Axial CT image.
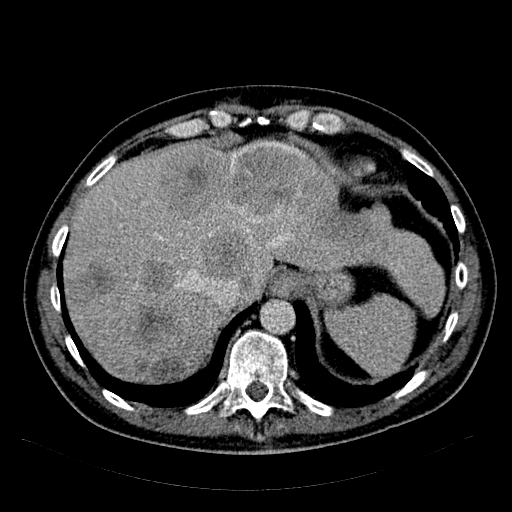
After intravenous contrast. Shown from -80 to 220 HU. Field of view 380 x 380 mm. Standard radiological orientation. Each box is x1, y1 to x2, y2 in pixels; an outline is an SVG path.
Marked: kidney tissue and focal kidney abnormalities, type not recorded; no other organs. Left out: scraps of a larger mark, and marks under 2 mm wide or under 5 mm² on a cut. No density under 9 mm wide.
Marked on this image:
No kidney is on this slice, which lies roughly 3 cm above the level of the kidneys.